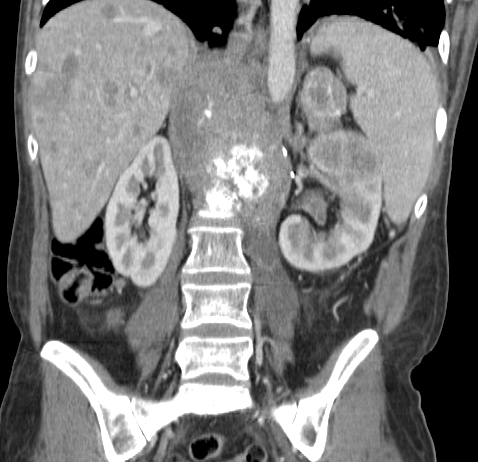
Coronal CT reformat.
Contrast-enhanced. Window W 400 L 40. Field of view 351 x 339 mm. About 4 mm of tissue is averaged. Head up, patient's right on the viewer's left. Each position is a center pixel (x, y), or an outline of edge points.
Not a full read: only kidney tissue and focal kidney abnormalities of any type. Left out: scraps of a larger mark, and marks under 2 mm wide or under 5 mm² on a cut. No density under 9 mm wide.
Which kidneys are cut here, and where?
Right kidney tissue: outline (158, 135) (165, 138) (170, 147) (179, 184) (179, 208) (175, 224) (176, 237) (172, 244) (171, 254) (167, 258) (165, 267) (159, 277) (147, 286) (139, 286) (131, 278) (121, 274) (116, 269) (109, 255) (109, 249) (106, 245) (106, 213) (108, 205) (111, 203) (112, 194) (121, 175) (132, 166) (132, 163) (136, 160) (145, 146). Left kidney tissue: outline (337, 132) (356, 133) (367, 139) (379, 152) (381, 168) (381, 206) (378, 213) (374, 238) (368, 247) (356, 255) (350, 261) (337, 268) (326, 268) (322, 271) (309, 271) (297, 267) (288, 260) (282, 249) (279, 236) (282, 224) (293, 214) (299, 214) (302, 218) (306, 219) (309, 223) (309, 230) (311, 232) (325, 233) (328, 235) (329, 235) (331, 231) (336, 227) (336, 224) (341, 221) (341, 215) (343, 211) (339, 185) (331, 176) (328, 176) (321, 172) (311, 161) (311, 149) (313, 142) (315, 140) (327, 137).
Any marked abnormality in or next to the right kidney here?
No. The right kidney shows no marked lesion here.
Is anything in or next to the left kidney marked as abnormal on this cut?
No. The left kidney shows no marked lesion here.